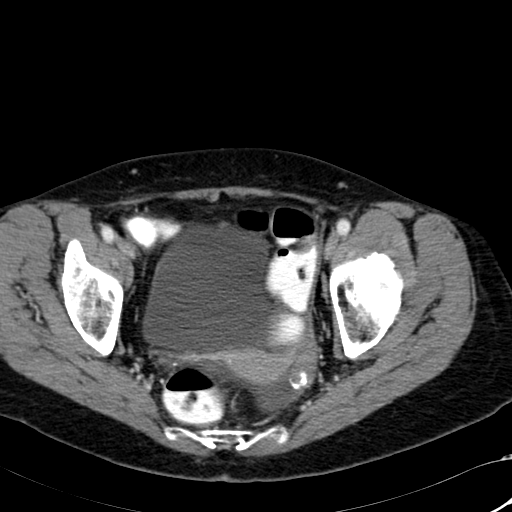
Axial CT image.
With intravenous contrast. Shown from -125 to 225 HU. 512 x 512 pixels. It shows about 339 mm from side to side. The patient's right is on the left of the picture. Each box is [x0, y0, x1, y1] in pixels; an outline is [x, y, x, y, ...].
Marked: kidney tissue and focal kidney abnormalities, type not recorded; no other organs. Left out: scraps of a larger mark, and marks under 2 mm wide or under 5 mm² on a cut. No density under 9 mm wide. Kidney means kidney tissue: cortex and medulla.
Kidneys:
The slice lies below the level of the kidney, by about 14 cm; no kidney tissue is cut.